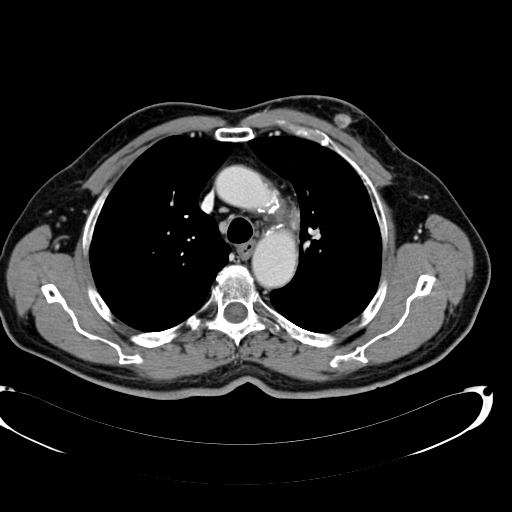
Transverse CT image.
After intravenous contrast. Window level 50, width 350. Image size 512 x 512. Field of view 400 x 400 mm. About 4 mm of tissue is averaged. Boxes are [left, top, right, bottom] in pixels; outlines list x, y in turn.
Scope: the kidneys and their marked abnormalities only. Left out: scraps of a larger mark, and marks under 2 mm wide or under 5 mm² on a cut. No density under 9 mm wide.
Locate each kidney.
The slice lies above the level of the kidney, by roughly 21 cm; no kidney tissue is cut.
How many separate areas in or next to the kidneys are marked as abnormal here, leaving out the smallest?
None.